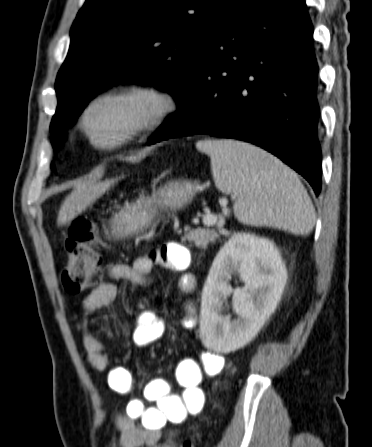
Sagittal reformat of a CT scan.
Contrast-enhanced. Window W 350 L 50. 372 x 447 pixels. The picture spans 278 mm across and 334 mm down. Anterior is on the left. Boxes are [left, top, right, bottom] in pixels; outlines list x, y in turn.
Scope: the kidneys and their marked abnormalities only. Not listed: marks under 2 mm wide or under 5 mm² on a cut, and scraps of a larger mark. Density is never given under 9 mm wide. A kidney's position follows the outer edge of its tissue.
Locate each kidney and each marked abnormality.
Left kidney [198, 230, 289, 356].
The left kidney shows no marked lesion here.